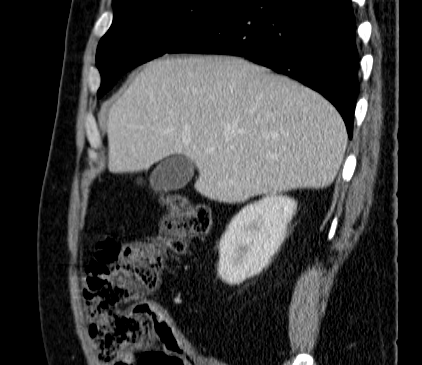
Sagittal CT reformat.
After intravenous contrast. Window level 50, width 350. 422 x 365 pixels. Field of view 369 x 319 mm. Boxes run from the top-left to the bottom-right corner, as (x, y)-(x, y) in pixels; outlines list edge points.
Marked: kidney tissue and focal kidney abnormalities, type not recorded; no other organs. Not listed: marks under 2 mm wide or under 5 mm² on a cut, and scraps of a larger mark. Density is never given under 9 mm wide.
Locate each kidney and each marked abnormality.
Right kidney (217, 193)-(297, 286).
No focal abnormality is marked in the right kidney on this image.